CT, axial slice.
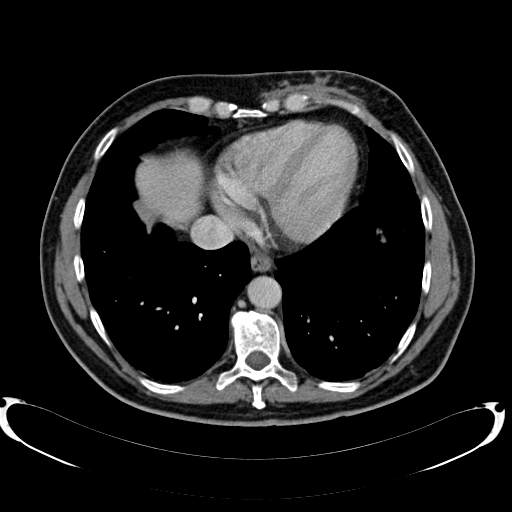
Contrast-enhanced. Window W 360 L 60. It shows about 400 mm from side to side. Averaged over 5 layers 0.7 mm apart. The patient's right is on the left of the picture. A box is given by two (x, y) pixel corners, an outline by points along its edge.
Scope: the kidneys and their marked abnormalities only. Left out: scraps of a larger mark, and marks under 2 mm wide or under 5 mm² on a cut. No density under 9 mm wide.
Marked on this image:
This slice is about 5 cm above the level of the kidneys and shows no kidney.